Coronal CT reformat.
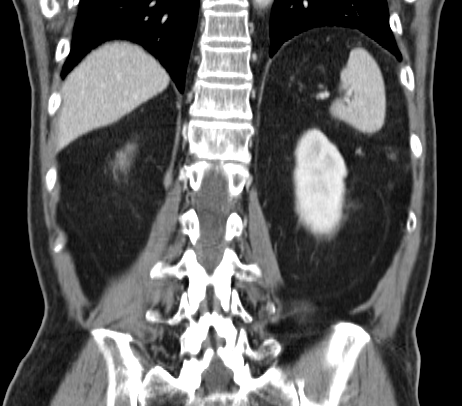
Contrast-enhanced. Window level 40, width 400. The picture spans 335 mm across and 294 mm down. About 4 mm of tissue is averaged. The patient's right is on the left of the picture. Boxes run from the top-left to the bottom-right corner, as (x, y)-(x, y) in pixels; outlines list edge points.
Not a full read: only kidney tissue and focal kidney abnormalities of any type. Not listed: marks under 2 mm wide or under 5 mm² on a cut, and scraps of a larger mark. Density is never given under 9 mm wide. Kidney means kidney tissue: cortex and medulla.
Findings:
The right renal parenchyma is at (115, 153)-(126, 168). Left kidney tissue: (292, 128)-(348, 235).
No focal lesion is recorded in either kidney on this cut.